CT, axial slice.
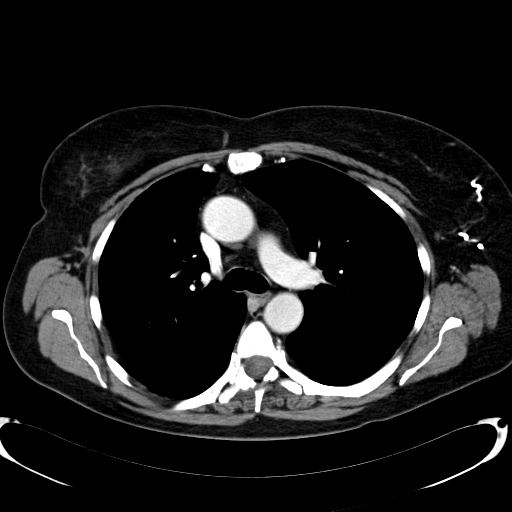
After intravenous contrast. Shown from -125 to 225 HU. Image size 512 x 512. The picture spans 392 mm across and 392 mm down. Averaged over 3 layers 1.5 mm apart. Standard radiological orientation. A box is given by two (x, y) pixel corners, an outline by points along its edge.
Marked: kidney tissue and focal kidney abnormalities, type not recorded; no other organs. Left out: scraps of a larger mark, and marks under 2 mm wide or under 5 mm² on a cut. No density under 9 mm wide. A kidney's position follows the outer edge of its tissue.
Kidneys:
The slice lies above the level of the kidneys, by roughly 19 cm; no kidney tissue is cut.